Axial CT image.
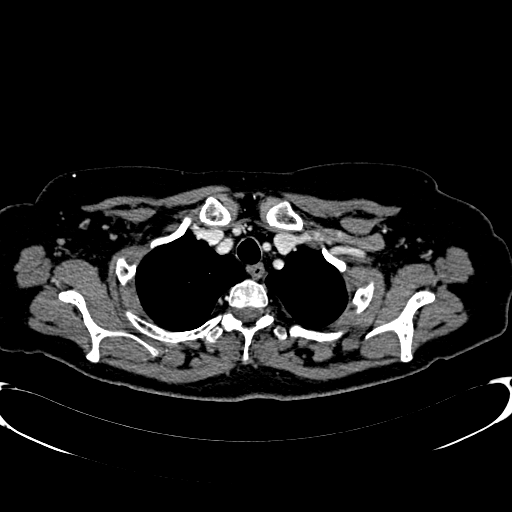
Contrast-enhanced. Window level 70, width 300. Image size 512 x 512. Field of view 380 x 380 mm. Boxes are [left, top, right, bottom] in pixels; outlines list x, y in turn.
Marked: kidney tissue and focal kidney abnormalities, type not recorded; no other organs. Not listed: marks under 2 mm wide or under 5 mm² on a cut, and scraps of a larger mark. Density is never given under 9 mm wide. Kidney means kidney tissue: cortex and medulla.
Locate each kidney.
The slice lies above the level of the kidney, by roughly 24 cm; no kidney tissue is cut.
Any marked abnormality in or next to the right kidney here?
No.
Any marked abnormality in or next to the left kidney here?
No.